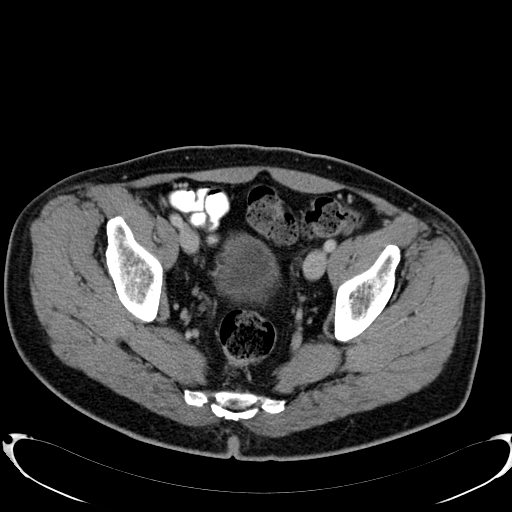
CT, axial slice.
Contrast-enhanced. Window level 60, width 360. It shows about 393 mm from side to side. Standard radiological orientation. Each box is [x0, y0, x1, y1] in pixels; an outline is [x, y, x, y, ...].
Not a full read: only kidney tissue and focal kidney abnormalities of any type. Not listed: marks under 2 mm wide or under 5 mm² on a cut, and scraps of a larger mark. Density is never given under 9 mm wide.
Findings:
This slice is roughly 12 cm below the level of the kidneys and shows no kidney.